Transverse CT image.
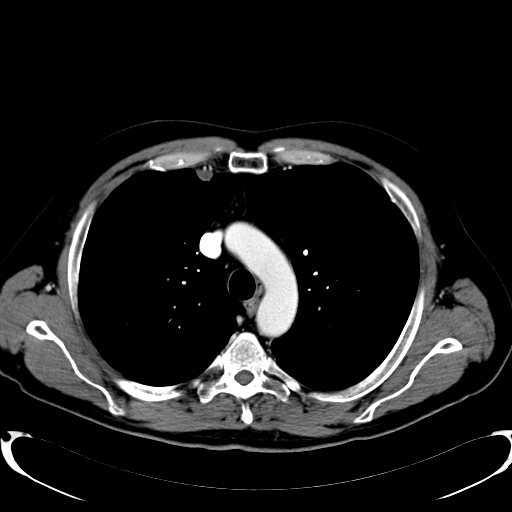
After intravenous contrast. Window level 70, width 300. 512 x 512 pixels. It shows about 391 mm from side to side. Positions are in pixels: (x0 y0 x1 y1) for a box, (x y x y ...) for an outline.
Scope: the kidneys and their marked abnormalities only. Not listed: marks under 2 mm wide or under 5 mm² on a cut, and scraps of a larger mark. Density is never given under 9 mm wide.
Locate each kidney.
The slice lies above the level of the kidney, by roughly 23 cm; no kidney tissue is cut.
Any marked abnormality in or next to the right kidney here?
No.
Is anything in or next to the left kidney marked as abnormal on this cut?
No.